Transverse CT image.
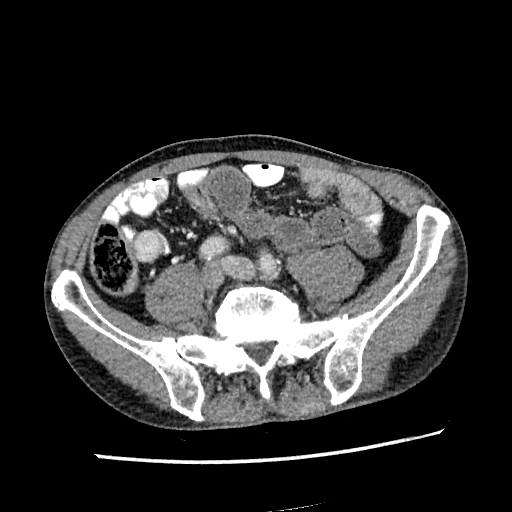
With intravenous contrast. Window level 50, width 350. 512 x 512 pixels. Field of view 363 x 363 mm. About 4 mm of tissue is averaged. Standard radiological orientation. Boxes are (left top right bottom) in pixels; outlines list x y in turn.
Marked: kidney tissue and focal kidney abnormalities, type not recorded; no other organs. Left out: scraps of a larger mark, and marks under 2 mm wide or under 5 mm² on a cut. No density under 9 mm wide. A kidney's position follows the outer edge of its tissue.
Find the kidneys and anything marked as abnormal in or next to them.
No kidney is on this slice, which lies roughly 3 cm below the level of the kidneys.